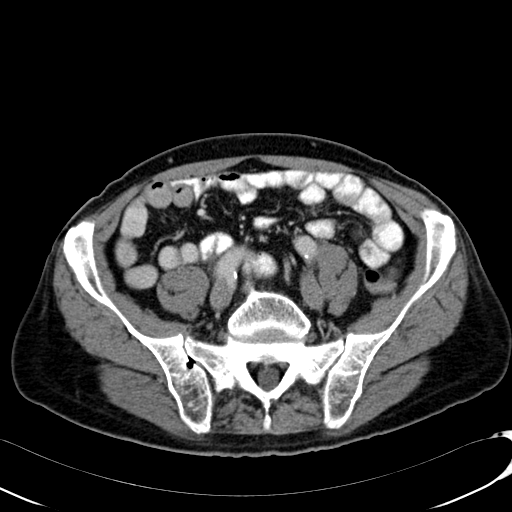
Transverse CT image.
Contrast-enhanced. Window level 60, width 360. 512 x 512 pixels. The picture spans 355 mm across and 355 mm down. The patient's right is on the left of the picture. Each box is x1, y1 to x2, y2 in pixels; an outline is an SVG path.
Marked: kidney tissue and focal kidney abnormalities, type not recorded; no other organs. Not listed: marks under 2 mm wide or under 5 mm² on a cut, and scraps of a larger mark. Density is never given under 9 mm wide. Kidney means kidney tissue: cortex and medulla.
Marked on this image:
This slice is roughly 6 cm below the level of the kidneys and shows no kidney.